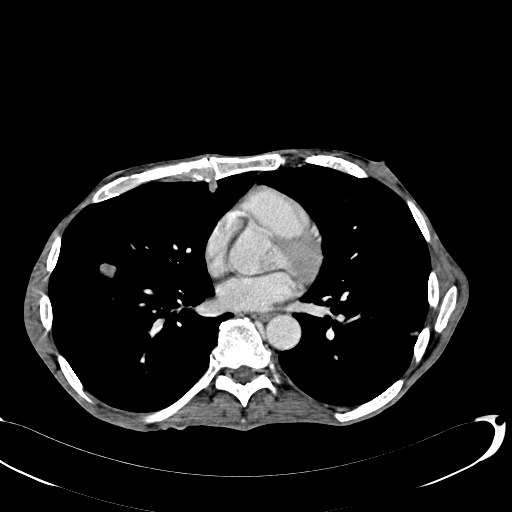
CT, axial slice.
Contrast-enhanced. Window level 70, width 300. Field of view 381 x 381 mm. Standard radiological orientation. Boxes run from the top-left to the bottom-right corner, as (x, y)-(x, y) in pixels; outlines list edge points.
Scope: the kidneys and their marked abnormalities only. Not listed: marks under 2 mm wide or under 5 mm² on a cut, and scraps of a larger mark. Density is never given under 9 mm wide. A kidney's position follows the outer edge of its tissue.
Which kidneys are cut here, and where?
This slice is about 16 cm above the level of the kidney and shows no kidney.
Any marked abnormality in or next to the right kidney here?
No.
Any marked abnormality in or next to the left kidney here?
No.